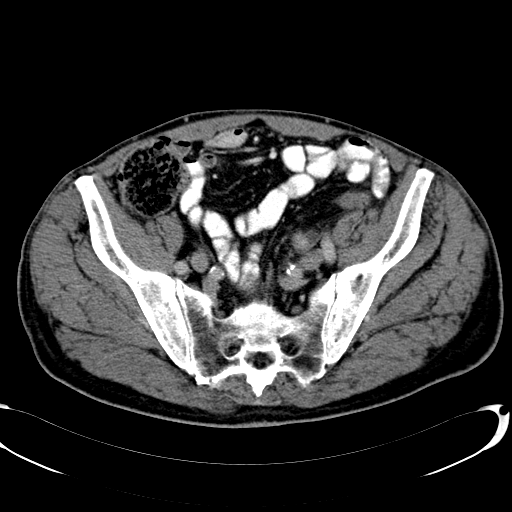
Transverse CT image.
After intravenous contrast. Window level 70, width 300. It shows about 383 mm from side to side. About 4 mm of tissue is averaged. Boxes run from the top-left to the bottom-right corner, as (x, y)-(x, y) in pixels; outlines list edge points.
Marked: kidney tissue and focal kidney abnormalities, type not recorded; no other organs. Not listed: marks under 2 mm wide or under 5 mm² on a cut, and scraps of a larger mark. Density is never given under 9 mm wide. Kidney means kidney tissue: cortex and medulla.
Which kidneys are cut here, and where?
No kidney is on this slice, which lies roughly 3 cm below the level of the kidneys.
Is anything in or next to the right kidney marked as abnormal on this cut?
No.
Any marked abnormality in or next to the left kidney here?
No.